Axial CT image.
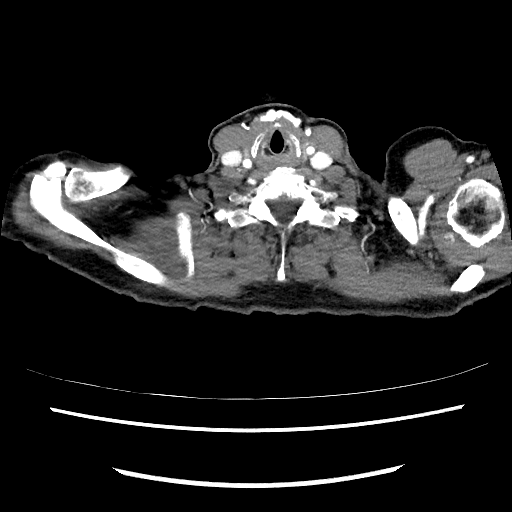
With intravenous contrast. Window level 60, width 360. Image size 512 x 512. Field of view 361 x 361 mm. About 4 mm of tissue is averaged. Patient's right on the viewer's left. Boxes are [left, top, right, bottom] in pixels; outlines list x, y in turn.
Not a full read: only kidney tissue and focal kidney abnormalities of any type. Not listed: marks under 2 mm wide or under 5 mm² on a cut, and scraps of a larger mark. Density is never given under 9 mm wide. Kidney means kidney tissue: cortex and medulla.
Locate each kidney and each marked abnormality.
This slice is roughly 24 cm above the level of the kidneys and shows no kidney.